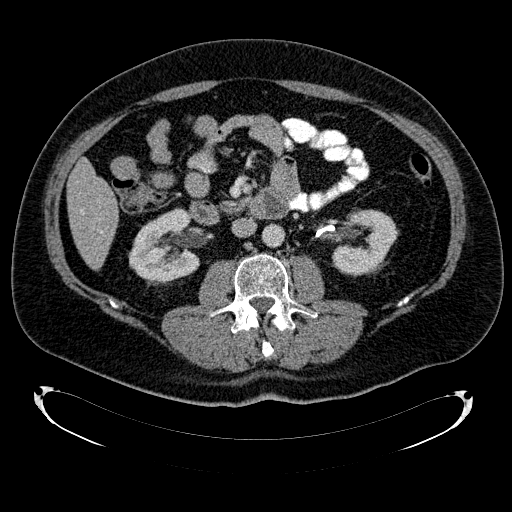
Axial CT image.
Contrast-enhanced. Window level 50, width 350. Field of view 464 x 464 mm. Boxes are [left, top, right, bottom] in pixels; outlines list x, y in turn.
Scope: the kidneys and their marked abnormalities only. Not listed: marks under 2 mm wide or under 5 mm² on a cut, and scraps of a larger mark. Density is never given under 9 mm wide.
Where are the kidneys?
Right kidney tissue: outline [177, 209, 185, 210, 189, 213, 189, 223, 182, 232, 177, 233, 176, 235, 170, 232, 163, 236, 157, 242, 157, 246, 159, 248, 167, 246, 169, 248, 169, 251, 164, 255, 167, 258, 173, 257, 175, 255, 188, 251, 198, 257, 200, 260, 198, 267, 191, 274, 189, 273, 185, 277, 164, 283, 155, 282, 140, 276, 131, 268, 129, 264, 129, 256, 133, 246, 133, 241, 143, 226, 156, 217], cut through its interpolar region. Left kidney tissue: outline [369, 209, 384, 212, 392, 218, 398, 231, 397, 238, 390, 247, 385, 258, 377, 267, 365, 273, 347, 275, 335, 265, 332, 258, 333, 253, 337, 247, 348, 246, 350, 249, 365, 249, 368, 246, 366, 238, 372, 234, 372, 230, 370, 228, 356, 225, 350, 222, 350, 217, 353, 213].
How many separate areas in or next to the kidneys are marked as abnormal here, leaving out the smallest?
None.
No focal abnormality is marked in either kidney on this image.